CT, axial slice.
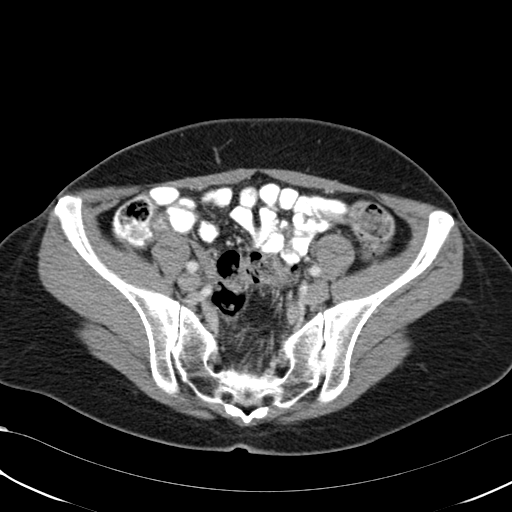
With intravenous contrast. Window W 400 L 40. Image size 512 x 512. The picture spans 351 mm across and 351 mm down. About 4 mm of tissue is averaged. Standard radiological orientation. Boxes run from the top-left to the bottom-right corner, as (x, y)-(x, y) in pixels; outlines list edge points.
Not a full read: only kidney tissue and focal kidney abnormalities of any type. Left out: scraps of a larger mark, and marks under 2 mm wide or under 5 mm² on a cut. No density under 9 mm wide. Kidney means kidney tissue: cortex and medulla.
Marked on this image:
The slice lies below the level of the kidneys, by about 9 cm; no kidney tissue is cut.